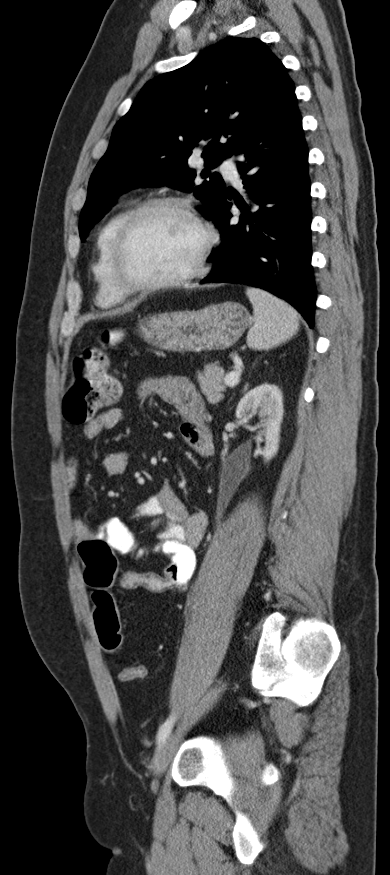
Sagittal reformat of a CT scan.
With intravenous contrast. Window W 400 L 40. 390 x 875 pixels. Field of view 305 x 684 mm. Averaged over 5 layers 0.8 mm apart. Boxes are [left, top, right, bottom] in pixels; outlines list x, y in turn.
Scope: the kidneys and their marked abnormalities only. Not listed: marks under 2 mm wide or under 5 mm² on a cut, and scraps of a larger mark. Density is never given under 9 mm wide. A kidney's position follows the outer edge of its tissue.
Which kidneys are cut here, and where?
Left kidney tissue: outline [262, 384, 276, 385, 282, 393, 283, 415, 279, 432, 279, 450, 269, 460, 266, 460, 264, 457, 264, 429, 259, 416, 256, 413, 252, 413, 239, 420, 236, 417, 237, 405, 244, 395, 251, 389].
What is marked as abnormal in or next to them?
No focal abnormality is marked in the left kidney on this image.